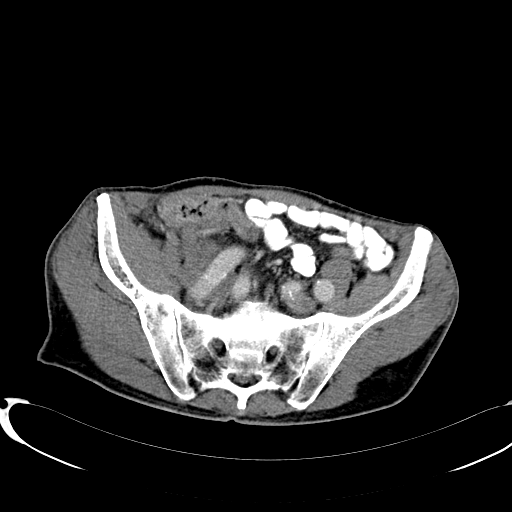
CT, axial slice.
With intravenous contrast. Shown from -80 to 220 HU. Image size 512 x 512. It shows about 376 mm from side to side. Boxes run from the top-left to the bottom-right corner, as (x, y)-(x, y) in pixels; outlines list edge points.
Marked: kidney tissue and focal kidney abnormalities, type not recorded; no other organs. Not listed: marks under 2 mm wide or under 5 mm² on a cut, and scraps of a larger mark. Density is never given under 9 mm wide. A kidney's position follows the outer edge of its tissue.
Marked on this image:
The slice lies below the level of the kidneys, by roughly 10 cm; no kidney tissue is cut.